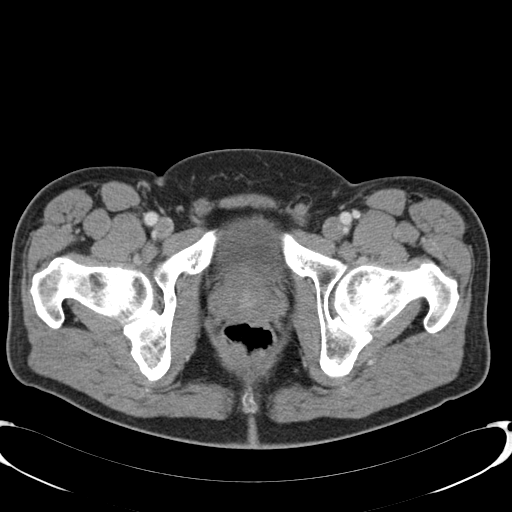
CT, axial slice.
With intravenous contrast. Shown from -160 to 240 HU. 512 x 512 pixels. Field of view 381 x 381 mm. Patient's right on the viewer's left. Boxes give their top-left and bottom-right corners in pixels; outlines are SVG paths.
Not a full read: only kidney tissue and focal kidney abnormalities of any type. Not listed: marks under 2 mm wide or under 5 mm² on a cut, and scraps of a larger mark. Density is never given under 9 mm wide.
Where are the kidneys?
No kidney is on this slice, which lies roughly 22 cm below the level of the kidneys.
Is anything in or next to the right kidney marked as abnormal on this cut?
No.
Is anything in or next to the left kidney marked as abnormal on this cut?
No.